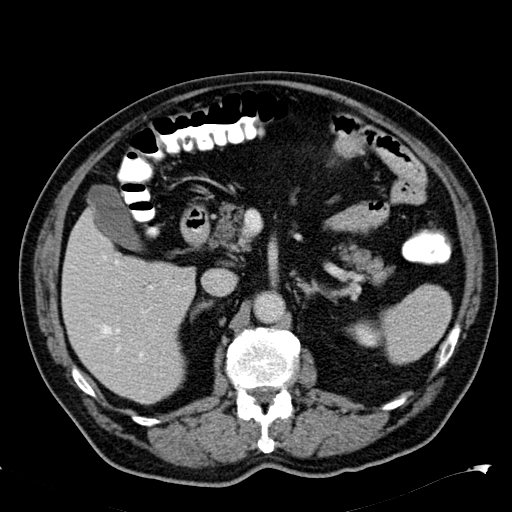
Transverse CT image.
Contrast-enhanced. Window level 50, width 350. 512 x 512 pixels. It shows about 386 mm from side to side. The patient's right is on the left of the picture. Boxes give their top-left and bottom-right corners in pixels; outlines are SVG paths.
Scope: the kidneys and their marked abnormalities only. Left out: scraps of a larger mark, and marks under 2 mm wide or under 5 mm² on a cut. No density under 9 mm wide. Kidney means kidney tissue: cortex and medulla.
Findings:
The right kidney is not seen on this cut. The left renal parenchyma is at x1=347 y1=322 x2=381 y2=348, at the level of its upper pole.
No focal abnormality is marked in the left kidney on this image.